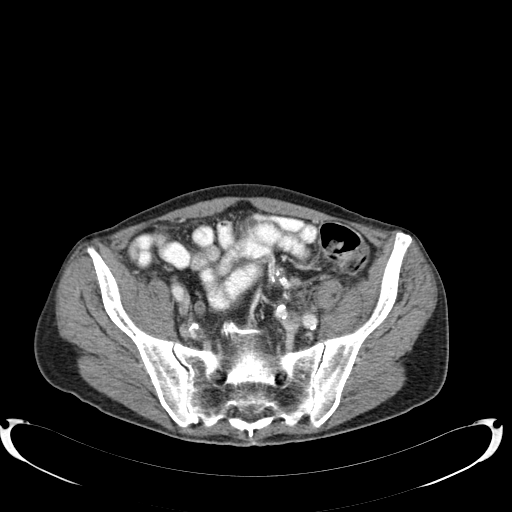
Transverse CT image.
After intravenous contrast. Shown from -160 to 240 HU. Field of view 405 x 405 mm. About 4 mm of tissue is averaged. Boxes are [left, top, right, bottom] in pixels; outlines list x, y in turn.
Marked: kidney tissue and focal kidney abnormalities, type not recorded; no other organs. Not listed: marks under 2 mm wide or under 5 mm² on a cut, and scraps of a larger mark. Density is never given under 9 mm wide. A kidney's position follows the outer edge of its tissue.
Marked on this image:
This slice is roughly 8 cm below the level of the kidney and shows no kidney.